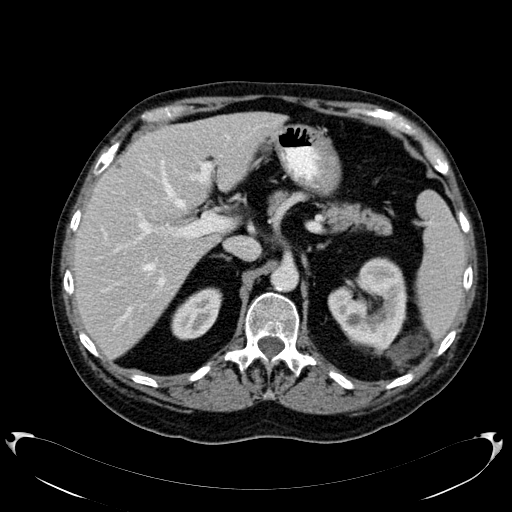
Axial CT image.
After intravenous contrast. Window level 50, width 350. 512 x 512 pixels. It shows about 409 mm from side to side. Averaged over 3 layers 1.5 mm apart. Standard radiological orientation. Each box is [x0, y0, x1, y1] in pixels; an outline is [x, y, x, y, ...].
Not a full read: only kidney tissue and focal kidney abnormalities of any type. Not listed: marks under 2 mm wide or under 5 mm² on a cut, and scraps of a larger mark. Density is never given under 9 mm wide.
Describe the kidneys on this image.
Right kidney [171, 287, 224, 341], cut through its upper pole. Left kidney tissue: outline [372, 259, 387, 259, 397, 265, 401, 271, 406, 286, 407, 298, 405, 318, 396, 337, 389, 345, 393, 347, 392, 351, 389, 353, 389, 356, 378, 350, 370, 349, 375, 347, 375, 346, 363, 346, 351, 343, 335, 319, 329, 306, 330, 294, 339, 288, 346, 287, 350, 289, 352, 298, 355, 301, 361, 302, 368, 307, 369, 312, 373, 317, 376, 316, 380, 312, 380, 306, 383, 301, 380, 298, 376, 297, 375, 295, 366, 292, 360, 285, 361, 269, 368, 261].
[{"finding": "focal lesion", "kidney": "left", "site": "posteromedial part", "size": "12 x 9 mm", "location": "[346, 313, 360, 326]"},
{"finding": "focal lesion", "kidney": "left", "site": "posterolateral part", "size": "33 x 16 mm", "density": "mean about -5 HU, lower than the kidney tissue beside it (about 110 HU)", "location": "outline [418, 331, 422, 331, 426, 338, 425, 348, 419, 356, 415, 358, 412, 358, 405, 363, 397, 363, 389, 357, 389, 352, 394, 347, 405, 341]"}]
No focal lesion is recorded in the right kidney on this cut.